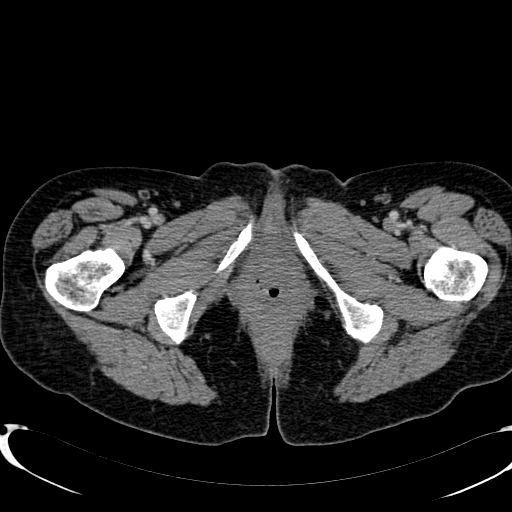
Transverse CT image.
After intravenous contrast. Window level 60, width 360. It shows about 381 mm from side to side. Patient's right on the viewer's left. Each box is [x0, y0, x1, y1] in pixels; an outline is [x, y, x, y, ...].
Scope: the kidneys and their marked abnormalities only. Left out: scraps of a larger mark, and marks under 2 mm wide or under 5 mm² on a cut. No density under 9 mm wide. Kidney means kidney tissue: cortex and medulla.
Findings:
The slice lies below the level of the kidneys, by roughly 20 cm; no kidney tissue is cut.